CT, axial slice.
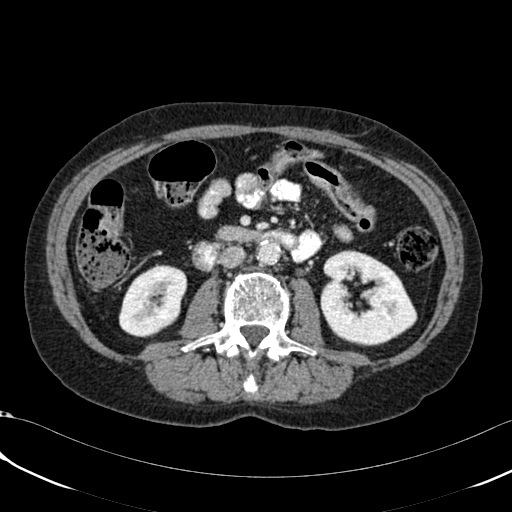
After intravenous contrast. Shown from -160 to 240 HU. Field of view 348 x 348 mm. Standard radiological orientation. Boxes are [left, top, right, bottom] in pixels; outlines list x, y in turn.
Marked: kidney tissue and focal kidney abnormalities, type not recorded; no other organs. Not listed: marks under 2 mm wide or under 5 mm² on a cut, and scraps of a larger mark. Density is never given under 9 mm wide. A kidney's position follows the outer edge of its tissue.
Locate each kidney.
The right renal parenchyma is at [117, 265, 189, 339], at the level of its lower third. Left kidney [319, 250, 419, 346].
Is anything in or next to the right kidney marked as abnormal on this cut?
No. No abnormality is recorded in the right kidney on this cut.
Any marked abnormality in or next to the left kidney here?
No. No focal abnormality is marked in the left kidney on this image.